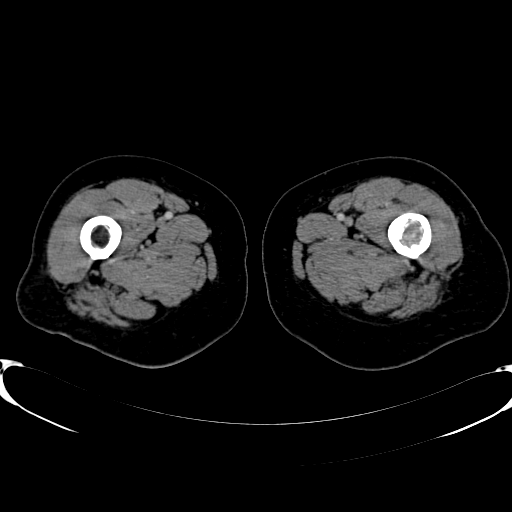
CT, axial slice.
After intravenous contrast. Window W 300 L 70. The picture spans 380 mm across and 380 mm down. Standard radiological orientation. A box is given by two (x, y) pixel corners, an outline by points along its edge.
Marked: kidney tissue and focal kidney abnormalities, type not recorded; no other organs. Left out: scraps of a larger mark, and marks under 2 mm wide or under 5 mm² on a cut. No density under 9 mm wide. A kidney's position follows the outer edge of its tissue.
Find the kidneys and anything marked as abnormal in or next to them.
This slice is about 27 cm below the level of the kidneys and shows no kidney.